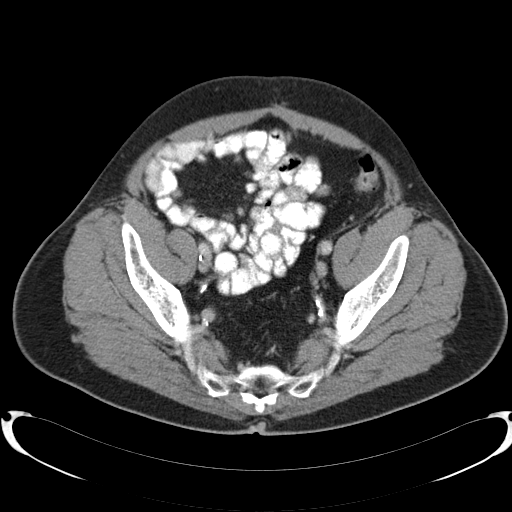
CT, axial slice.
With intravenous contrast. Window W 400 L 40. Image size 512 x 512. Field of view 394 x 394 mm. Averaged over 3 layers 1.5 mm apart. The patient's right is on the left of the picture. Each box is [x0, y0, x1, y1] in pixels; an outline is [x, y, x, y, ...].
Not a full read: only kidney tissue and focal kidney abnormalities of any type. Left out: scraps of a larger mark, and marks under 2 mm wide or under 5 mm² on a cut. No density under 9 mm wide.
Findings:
The slice lies below the level of the kidneys, by roughly 12 cm; no kidney tissue is cut.